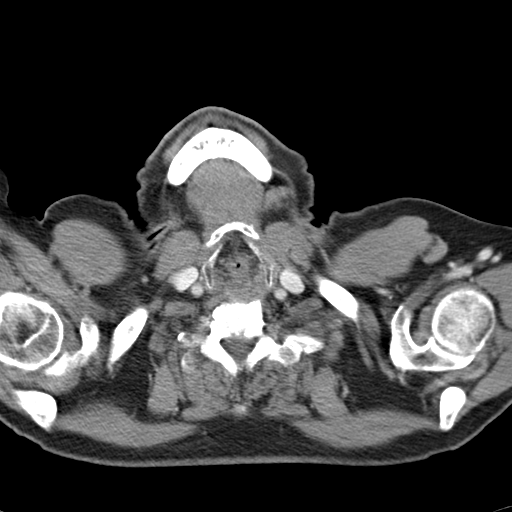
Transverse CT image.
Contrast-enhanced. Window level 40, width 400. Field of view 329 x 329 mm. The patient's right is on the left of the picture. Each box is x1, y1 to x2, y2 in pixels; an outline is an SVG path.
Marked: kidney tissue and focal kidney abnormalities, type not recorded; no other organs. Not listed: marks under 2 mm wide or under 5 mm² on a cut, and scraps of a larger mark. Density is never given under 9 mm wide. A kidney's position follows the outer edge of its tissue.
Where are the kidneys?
The slice lies above the level of the kidneys, by roughly 24 cm; no kidney tissue is cut.
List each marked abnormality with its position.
None.